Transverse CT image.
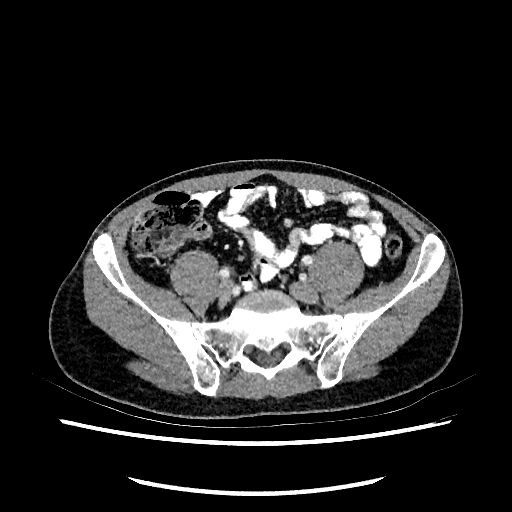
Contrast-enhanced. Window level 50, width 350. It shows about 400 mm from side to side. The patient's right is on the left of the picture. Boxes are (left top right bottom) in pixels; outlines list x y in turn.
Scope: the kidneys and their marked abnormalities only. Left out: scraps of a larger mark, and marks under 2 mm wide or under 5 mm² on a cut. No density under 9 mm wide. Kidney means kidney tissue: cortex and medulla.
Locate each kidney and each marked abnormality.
No kidney is on this slice, which lies roughly 8 cm below the level of the kidneys.